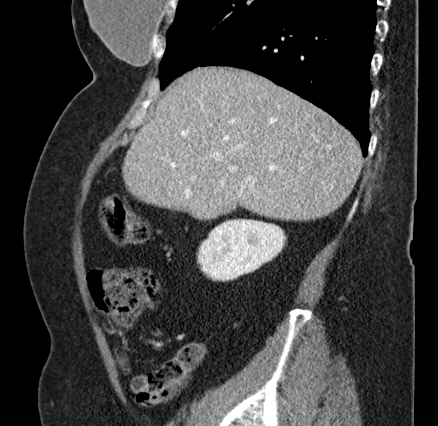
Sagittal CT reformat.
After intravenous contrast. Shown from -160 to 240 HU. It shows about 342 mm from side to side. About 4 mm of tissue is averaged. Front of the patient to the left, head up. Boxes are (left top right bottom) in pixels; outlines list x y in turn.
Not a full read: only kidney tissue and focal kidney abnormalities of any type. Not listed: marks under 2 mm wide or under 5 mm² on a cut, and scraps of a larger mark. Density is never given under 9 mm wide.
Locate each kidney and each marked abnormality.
Right kidney tissue: outline (235 219 254 220 276 226 283 232 283 247 281 251 271 260 264 263 258 268 240 275 238 277 224 280 209 277 203 272 202 265 198 259 200 247 211 232 226 221).
Focal abnormality of the right kidney, anterior part, 0.5 x 0.5 cm, at (195 262 204 271).